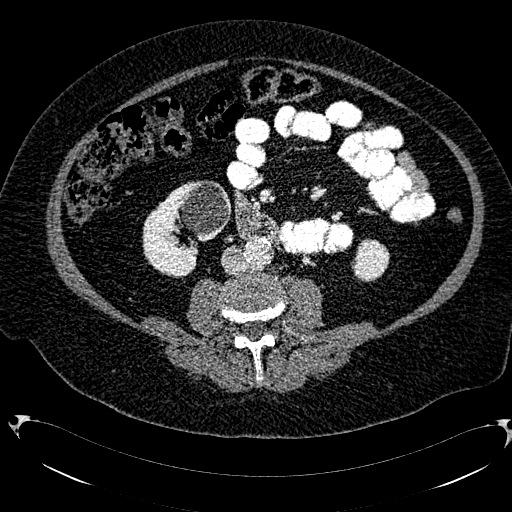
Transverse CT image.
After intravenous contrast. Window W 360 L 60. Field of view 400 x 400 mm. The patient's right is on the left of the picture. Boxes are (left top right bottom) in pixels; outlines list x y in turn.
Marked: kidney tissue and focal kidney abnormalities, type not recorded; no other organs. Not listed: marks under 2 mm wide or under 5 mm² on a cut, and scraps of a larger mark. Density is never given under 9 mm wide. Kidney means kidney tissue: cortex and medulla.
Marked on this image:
Right kidney tissue: outline (196 181 213 181 224 188 231 203 231 217 225 228 212 239 202 240 197 238 194 232 210 232 217 229 222 224 227 214 227 206 220 190 212 185 202 185 191 192 182 208 182 218 180 218 177 222 176 235 181 243 193 250 195 256 195 265 190 273 183 276 172 276 160 271 151 262 144 244 144 225 148 217 154 211 157 211 157 208 166 198 180 187). Left kidney tissue: outline (365 239 372 239 373 241 379 242 387 250 389 255 387 269 378 279 371 280 370 282 362 282 361 280 358 280 356 276 353 274 353 267 358 263 356 259 356 252 361 242); the slice crosses its lower pole.
Abnormality of the right kidney, at (152 205 158 213); under 5 mm on this cut. 39 mm abnormality of the right kidney, anteromedial part, outline (201 185 213 185 220 189 227 205 227 215 222 225 218 229 207 233 196 233 191 231 184 224 182 218 182 207 186 198 193 189); mean about 10 HU, darker than the nearby kidney tissue (about 140 HU). Abnormality of the left kidney, at (350 261 359 265); seen only at its margin on this cut.
Impression: three marked abnormalities on this image.